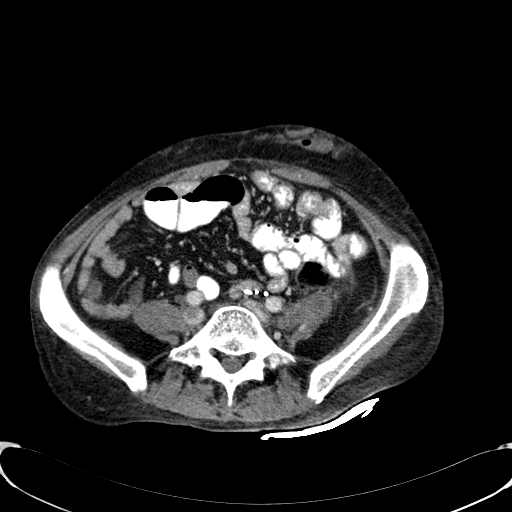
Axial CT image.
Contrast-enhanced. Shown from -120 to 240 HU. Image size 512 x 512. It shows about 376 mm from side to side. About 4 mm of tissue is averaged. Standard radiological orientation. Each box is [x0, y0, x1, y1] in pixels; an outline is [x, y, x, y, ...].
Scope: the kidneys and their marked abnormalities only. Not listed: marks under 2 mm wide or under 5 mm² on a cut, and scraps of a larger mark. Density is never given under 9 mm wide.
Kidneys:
This slice is roughly 5 cm below the level of the kidneys and shows no kidney.